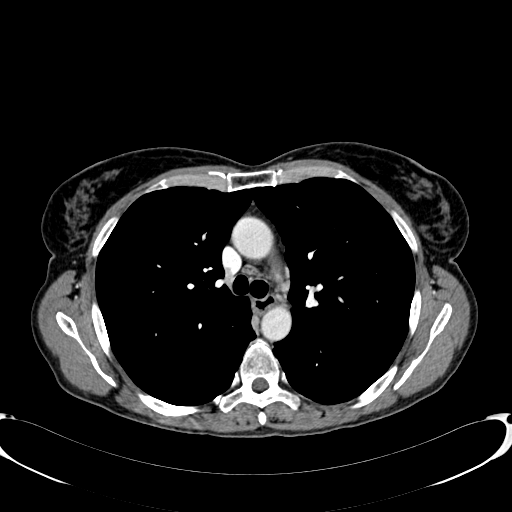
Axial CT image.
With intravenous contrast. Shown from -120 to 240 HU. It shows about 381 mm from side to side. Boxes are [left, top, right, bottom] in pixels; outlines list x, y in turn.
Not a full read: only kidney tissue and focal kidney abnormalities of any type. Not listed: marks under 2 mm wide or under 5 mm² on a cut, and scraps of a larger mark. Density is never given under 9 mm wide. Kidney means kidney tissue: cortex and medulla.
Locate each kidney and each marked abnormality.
No kidney is on this slice, which lies roughly 17 cm above the level of the kidneys.